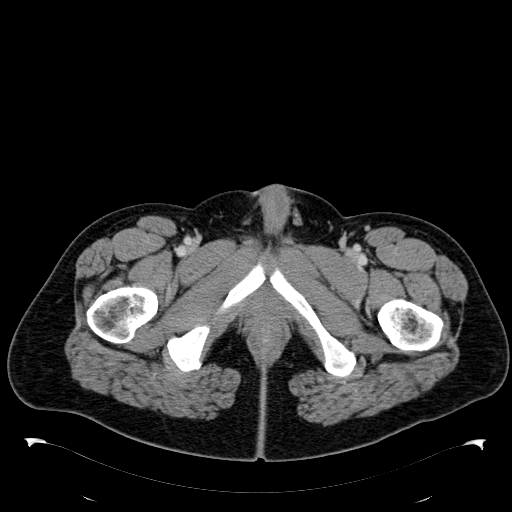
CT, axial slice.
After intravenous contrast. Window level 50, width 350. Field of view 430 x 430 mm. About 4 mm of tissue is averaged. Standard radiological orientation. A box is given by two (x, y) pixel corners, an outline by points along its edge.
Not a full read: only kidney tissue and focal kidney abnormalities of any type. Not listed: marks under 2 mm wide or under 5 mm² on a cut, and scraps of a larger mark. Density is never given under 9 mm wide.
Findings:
This slice is about 25 cm below the level of the kidneys and shows no kidney.